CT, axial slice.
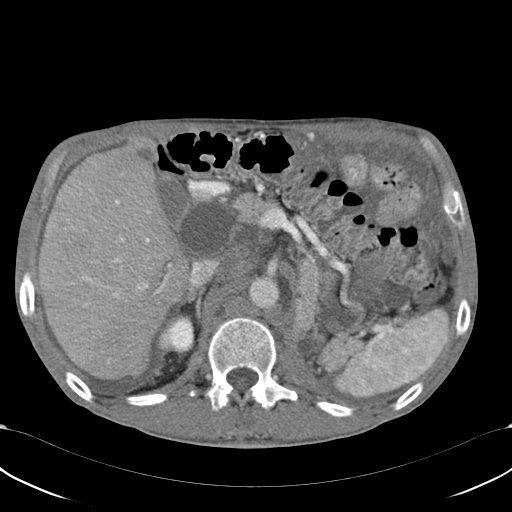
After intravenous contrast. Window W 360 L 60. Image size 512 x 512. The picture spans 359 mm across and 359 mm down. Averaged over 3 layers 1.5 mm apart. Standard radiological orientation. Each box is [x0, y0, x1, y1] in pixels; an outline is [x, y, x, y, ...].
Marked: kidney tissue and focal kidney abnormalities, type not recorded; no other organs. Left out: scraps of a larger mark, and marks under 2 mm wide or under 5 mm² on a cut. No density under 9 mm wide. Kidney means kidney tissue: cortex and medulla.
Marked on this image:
Right kidney tissue: outline [181, 318, 188, 319, 190, 321, 191, 326, 193, 327, 193, 334, 194, 335, 193, 345, 190, 348, 185, 349, 184, 351, 178, 351, 177, 349, 173, 348, 165, 349, 161, 345, 161, 337, 163, 336, 164, 332, 175, 321, 177, 321, 178, 319], at the level of its upper pole. No left kidney on this image.
No focal abnormality is marked in the right kidney on this image.